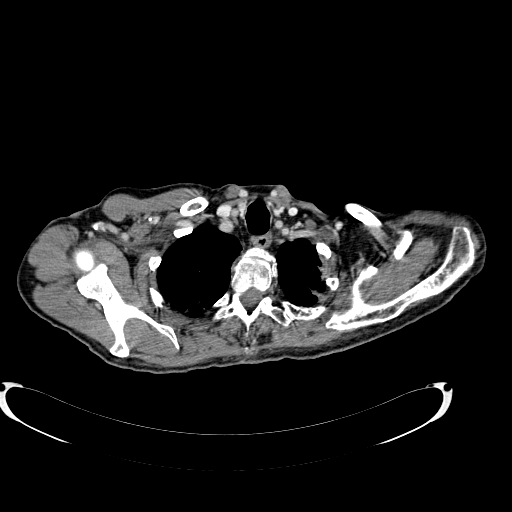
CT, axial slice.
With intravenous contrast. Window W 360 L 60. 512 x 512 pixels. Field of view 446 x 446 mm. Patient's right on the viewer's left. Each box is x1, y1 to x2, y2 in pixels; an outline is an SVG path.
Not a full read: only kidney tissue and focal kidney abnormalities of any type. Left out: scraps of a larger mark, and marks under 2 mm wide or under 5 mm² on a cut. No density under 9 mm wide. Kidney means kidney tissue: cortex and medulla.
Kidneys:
No kidney is on this slice, which lies about 27 cm above the level of the kidneys.